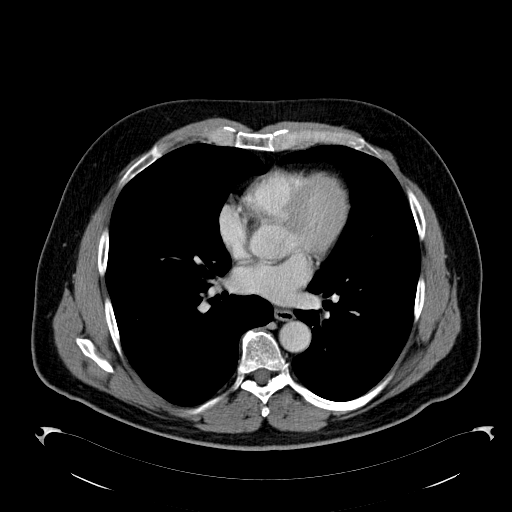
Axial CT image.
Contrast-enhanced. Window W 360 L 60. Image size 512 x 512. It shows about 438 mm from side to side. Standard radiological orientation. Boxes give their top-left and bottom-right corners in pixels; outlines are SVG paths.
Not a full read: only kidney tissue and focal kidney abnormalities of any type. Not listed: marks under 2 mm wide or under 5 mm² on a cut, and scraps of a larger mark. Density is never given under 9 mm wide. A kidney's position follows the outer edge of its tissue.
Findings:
No kidney is on this slice, which lies roughly 13 cm above the level of the kidneys.